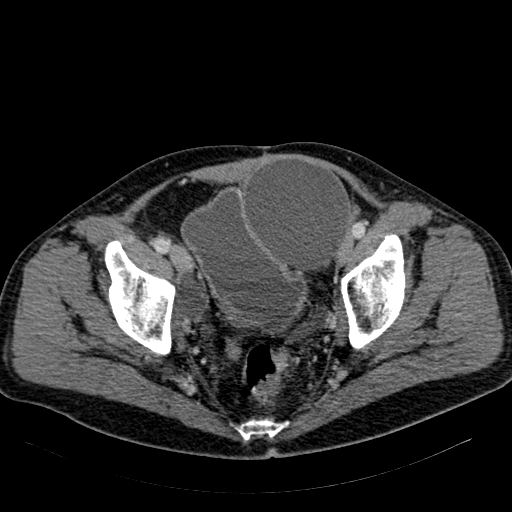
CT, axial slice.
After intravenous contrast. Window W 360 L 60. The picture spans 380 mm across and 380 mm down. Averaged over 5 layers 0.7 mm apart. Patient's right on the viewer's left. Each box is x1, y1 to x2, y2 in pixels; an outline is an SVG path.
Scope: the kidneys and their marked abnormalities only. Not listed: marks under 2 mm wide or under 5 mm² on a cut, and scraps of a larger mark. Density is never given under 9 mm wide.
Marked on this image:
The slice lies below the level of the kidneys, by about 13 cm; no kidney tissue is cut.